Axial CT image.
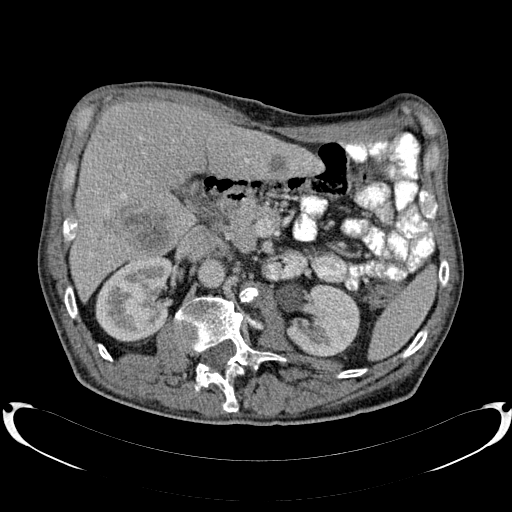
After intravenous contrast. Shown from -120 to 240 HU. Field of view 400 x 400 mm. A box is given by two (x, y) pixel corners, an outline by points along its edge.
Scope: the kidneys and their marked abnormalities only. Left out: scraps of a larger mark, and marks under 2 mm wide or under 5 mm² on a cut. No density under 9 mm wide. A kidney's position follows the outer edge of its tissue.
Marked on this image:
Right kidney tissue: outline (158, 256) (164, 257) (165, 259) (169, 260) (172, 264) (172, 270) (170, 271) (168, 278) (166, 279) (165, 283) (161, 286) (158, 293) (155, 296) (155, 302) (163, 303) (168, 308) (168, 317) (166, 318) (164, 325) (155, 334) (145, 339) (115, 339) (112, 335) (110, 335) (102, 328) (96, 317) (97, 296) (99, 295) (101, 288) (116, 271) (123, 268) (129, 262) (136, 260) (138, 257), at the level of its middle third. Left kidney tissue: outline (316, 285) (330, 285) (331, 287) (338, 288) (341, 291) (347, 293) (356, 302) (360, 310) (360, 326) (356, 338) (349, 345) (348, 348) (335, 356) (323, 357) (310, 355) (309, 353) (303, 351) (295, 342) (293, 342) (288, 335) (288, 329) (292, 321) (299, 321) (305, 319) (309, 323) (311, 323) (319, 316) (315, 314) (314, 303) (311, 302) (311, 289).
No focal abnormality is recorded in either kidney on this cut.